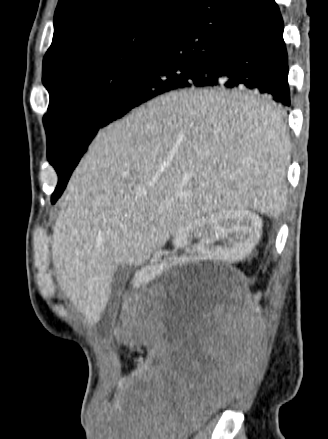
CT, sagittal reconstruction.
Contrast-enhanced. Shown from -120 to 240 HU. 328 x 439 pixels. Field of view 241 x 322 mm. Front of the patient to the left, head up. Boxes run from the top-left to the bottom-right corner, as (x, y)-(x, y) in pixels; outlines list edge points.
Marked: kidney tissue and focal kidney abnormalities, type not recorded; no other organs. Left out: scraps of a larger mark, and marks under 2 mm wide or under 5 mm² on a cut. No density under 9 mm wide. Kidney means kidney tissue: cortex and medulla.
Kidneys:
Right kidney tissue: (131, 206)-(265, 291).
No focal abnormality is recorded in the right kidney on this cut.